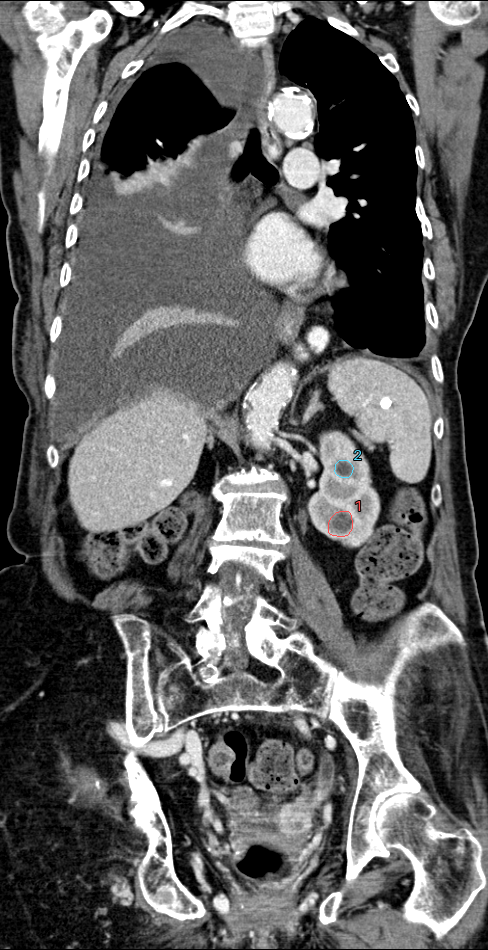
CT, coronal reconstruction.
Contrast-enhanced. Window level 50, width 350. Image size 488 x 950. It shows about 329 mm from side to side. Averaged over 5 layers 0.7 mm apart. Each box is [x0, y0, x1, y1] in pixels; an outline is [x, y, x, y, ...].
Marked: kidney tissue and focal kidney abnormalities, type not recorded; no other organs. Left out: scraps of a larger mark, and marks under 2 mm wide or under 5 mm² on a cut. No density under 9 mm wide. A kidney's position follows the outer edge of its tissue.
The right kidney is not seen on this cut. Left kidney tissue: outline [329, 432, 339, 432, 347, 436, 353, 442, 357, 449, 363, 454, 370, 468, 371, 485, 375, 490, 380, 502, 380, 512, 373, 532, 367, 540, 356, 547, 335, 541, 320, 531, 312, 521, 308, 509, 310, 500, 319, 490, 321, 476, 324, 471, 324, 466, 319, 454, 320, 439, 322, 435].
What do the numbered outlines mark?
1. The left kidney has a focal abnormality of 18 x 15 mm, lower pole, average density 25 HU, lower than the kidney tissue beside it (about 125 HU).
2. The left kidney has a focal abnormality of 11 x 11 mm, about 5 HU inside, close to water in density.